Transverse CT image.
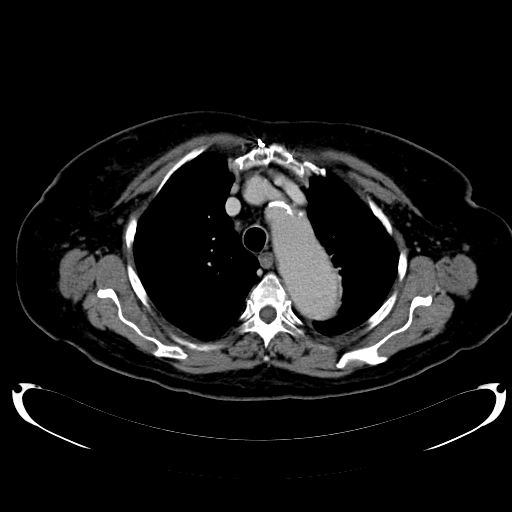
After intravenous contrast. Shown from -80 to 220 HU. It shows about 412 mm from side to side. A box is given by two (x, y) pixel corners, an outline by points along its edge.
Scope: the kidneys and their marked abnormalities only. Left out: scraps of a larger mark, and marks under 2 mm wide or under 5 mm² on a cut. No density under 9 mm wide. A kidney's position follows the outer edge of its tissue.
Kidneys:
The slice lies above the level of the kidneys, by roughly 20 cm; no kidney tissue is cut.